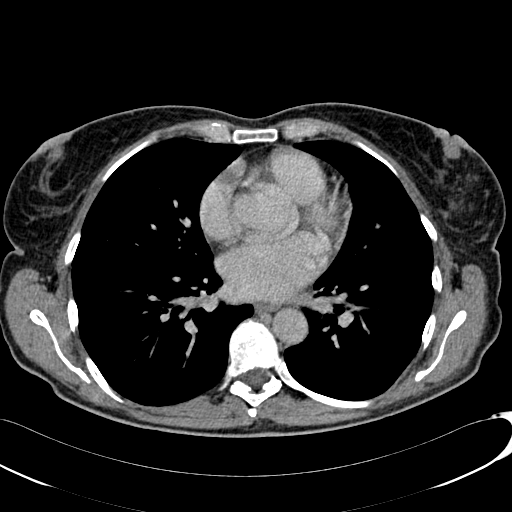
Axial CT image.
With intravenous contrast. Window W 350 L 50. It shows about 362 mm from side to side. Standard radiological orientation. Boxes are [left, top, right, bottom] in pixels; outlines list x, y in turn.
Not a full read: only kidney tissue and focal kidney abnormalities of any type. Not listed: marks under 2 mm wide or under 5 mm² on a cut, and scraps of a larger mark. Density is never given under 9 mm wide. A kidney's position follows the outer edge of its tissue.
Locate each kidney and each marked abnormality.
The slice lies above the level of the kidneys, by roughly 8 cm; no kidney tissue is cut.